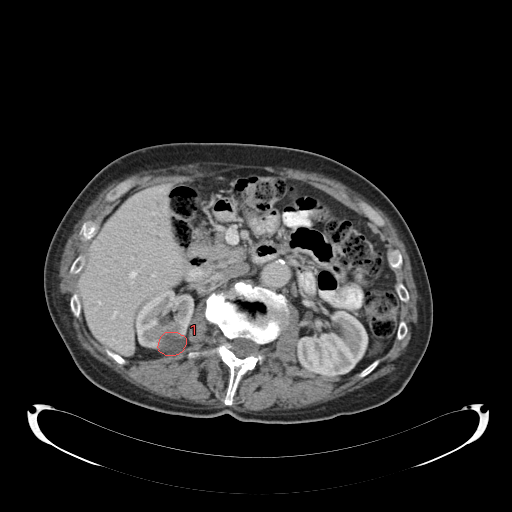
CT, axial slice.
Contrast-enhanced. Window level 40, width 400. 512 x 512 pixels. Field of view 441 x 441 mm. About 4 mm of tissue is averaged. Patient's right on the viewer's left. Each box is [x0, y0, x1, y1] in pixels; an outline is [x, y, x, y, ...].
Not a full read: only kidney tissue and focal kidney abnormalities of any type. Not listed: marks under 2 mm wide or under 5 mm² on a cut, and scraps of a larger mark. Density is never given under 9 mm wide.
Right kidney tissue: outline [164, 289, 173, 290, 176, 296, 187, 294, 191, 296, 194, 300, 194, 312, 192, 320, 190, 321, 188, 326, 186, 332, 187, 336, 181, 337, 177, 334, 166, 334, 162, 338, 159, 348, 145, 347, 139, 341, 136, 329, 136, 318, 139, 310, 142, 308, 143, 305, 146, 302, 148, 302, 153, 296, 155, 296, 159, 291]. Left kidney tissue: [295, 309, 370, 378], at the level of its middle third.
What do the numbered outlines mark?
1. 24 mm abnormality of the right kidney, posterior part, attenuation near 10 HU, hypodense to the adjacent parenchyma (70 HU).
Marked but not outlined on the picture:
Left renal abnormality, at [332, 365, 341, 373]; only its edge is cut here.